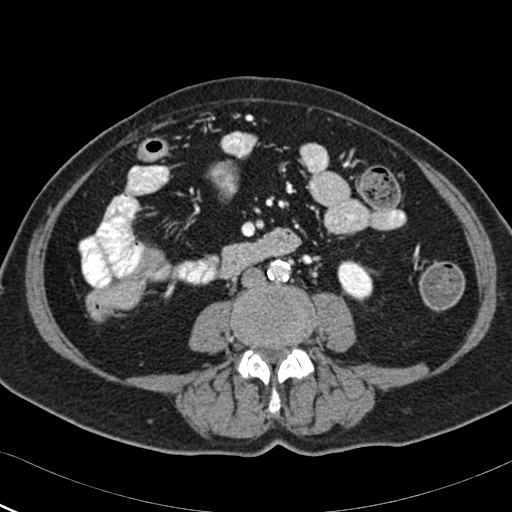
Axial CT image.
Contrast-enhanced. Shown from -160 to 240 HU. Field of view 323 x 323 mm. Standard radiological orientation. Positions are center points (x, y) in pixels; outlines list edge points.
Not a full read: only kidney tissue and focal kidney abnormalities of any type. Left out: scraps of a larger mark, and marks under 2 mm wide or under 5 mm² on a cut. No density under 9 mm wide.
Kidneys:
The right kidney ends at about this level. Left kidney tissue: outline (344, 263) (356, 264) (366, 272) (372, 282) (371, 294) (368, 297) (358, 299) (352, 296) (345, 290) (340, 281) (339, 276) (339, 269), at the level of its lower third.
No focal abnormality is marked in the left kidney on this image.